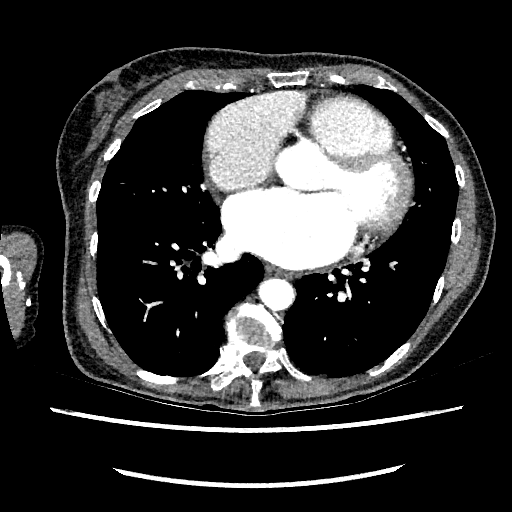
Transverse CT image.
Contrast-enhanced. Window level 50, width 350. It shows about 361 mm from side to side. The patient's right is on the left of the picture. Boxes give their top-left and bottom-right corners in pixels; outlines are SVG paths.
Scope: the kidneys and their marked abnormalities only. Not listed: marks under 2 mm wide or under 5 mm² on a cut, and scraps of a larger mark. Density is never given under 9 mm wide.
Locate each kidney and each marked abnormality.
This slice is about 6 cm above the level of the kidneys and shows no kidney.